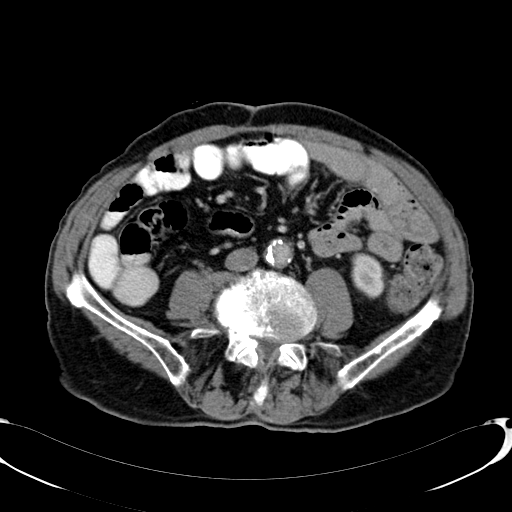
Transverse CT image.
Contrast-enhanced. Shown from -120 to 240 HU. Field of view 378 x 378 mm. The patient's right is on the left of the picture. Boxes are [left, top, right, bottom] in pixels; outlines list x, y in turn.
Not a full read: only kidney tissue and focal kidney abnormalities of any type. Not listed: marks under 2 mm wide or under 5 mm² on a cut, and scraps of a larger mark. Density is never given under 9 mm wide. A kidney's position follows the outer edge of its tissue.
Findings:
The right kidney is not seen on this cut. Left kidney tissue: [350, 253, 385, 299]; the slice crosses its lower pole.
No focal lesion is recorded in the left kidney on this cut.